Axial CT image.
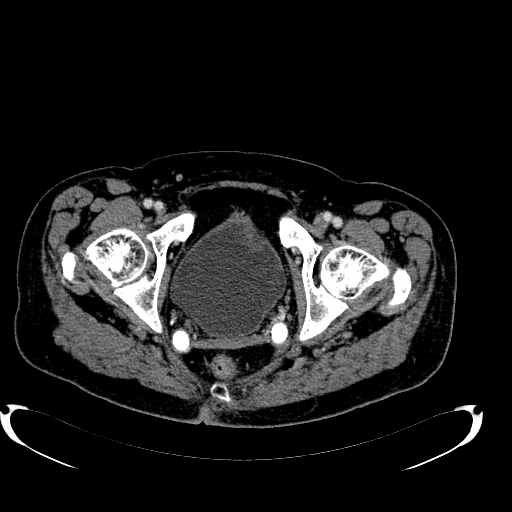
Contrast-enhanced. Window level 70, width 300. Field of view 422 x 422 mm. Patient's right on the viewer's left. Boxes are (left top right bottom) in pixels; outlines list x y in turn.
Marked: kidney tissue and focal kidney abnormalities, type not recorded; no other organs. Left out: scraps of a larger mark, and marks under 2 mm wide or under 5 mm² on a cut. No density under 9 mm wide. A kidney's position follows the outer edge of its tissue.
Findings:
No kidney is on this slice, which lies about 19 cm below the level of the kidneys.